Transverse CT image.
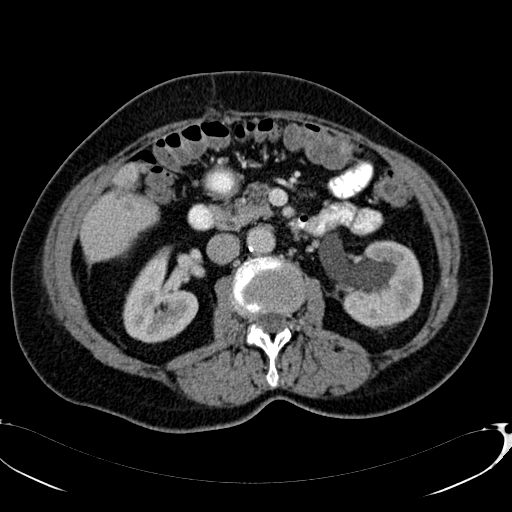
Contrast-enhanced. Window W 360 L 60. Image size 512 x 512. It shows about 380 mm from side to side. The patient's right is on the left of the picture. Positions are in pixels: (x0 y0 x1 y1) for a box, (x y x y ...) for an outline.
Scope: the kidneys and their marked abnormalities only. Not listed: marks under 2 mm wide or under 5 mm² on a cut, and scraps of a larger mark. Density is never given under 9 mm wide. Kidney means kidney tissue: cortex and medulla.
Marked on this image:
Right kidney (122 247 201 344). Left kidney (343 239 425 329).
No focal lesion is recorded in either kidney on this cut.